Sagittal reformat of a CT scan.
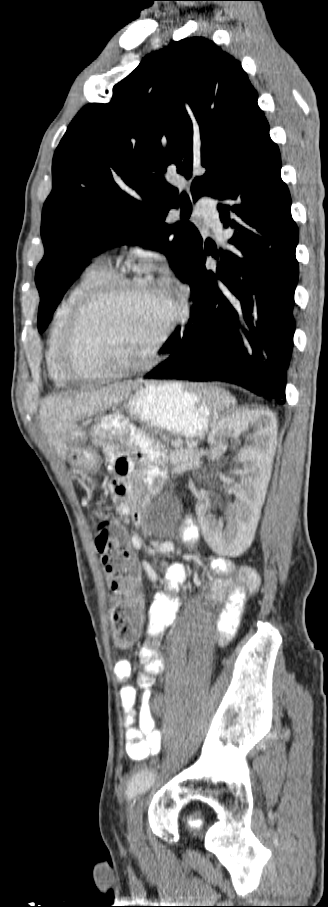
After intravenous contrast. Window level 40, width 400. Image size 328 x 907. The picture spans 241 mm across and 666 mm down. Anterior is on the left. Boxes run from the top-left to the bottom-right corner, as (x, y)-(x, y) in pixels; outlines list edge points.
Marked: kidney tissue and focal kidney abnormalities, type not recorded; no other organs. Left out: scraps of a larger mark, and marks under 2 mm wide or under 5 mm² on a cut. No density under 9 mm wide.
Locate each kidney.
Left kidney tissue: (194, 402)-(280, 558).
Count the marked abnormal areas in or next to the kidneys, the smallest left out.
None.
The left kidney shows no marked abnormality here.